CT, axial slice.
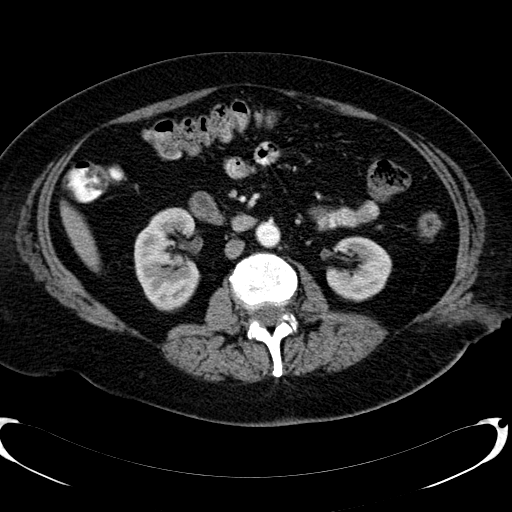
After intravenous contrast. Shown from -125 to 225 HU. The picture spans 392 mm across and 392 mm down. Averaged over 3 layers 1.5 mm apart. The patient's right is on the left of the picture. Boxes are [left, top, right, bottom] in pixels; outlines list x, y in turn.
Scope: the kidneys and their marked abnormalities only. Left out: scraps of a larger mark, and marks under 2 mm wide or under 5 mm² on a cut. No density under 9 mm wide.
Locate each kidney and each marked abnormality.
The right renal parenchyma is at [132, 206, 202, 313]. Left kidney [325, 235, 393, 302].
No focal abnormality is marked in either kidney on this image.